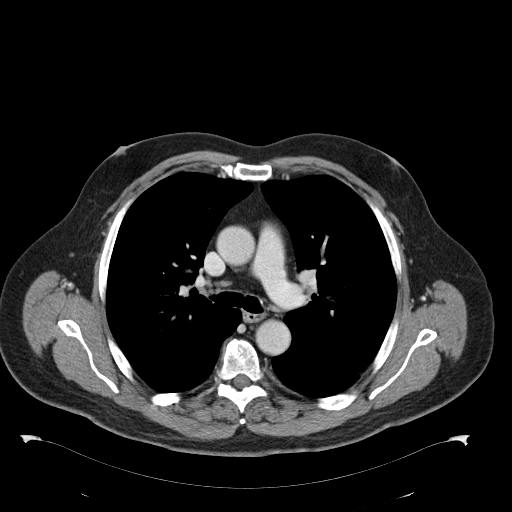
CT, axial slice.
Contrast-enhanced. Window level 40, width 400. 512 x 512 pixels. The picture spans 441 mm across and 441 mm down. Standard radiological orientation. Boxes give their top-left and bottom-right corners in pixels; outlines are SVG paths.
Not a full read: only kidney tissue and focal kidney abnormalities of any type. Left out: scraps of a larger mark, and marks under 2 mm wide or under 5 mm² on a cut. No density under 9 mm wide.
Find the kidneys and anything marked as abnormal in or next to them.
The slice lies above the level of the kidneys, by about 14 cm; no kidney tissue is cut.